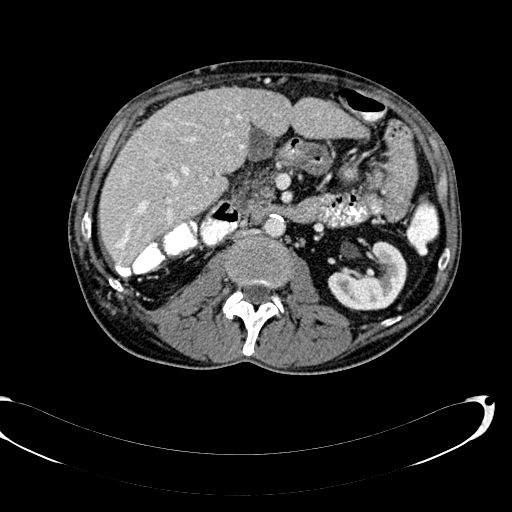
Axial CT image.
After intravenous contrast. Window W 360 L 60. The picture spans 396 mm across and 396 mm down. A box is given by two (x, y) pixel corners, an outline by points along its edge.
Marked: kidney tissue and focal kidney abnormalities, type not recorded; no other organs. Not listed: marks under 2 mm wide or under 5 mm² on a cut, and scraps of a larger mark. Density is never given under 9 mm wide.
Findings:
There is no right kidney. Left kidney tissue: outline (376, 242) (387, 242) (389, 244) (392, 244) (401, 252) (403, 259) (406, 262) (405, 284) (403, 285) (402, 290) (398, 294) (396, 300) (387, 308) (370, 310) (349, 308) (348, 306) (340, 303) (336, 299) (330, 287) (328, 286) (328, 279) (332, 274) (340, 272) (344, 272) (348, 275) (352, 275) (358, 281) (360, 281) (361, 279) (368, 277) (379, 279) (382, 278) (385, 270) (376, 261) (376, 258) (372, 253) (372, 247), at the level of its middle third.
No focal abnormality is marked in the left kidney on this image.